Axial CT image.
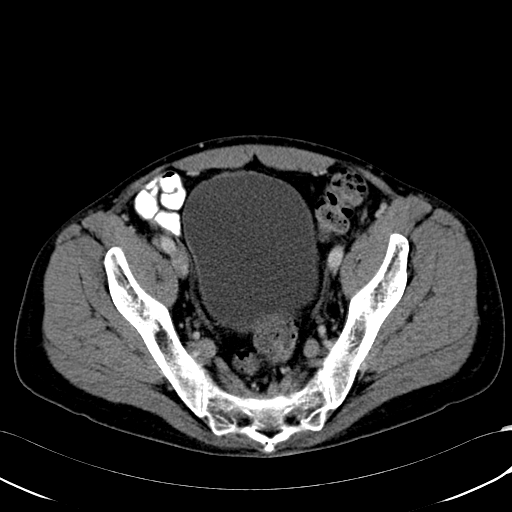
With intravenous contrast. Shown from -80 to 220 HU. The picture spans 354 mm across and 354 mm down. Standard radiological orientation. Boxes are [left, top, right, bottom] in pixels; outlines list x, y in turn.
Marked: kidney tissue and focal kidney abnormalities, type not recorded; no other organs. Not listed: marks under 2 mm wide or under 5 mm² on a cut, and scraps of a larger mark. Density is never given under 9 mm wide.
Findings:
This slice is about 12 cm below the level of the kidneys and shows no kidney.